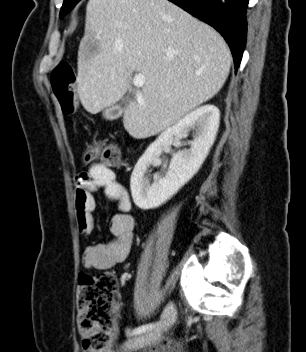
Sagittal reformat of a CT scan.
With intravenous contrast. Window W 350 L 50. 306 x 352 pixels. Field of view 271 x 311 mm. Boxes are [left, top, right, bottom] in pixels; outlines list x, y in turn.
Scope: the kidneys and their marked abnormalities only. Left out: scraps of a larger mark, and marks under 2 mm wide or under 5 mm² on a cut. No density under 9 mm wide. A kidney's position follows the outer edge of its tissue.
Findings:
Right kidney tissue: [128, 102, 222, 211].
No lesion is recorded in the right kidney on this cut.